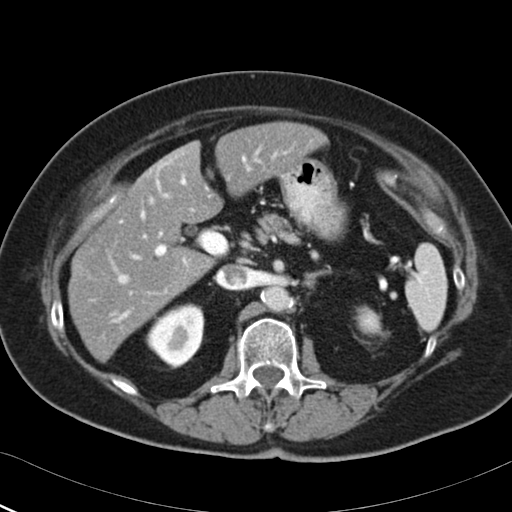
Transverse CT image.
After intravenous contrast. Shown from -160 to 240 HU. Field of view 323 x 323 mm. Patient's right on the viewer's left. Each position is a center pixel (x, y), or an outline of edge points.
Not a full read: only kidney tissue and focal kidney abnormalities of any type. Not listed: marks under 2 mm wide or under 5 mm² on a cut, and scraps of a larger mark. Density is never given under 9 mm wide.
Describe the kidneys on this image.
Right kidney tissue: outline (188, 305) (193, 305) (198, 308) (203, 316) (204, 330) (202, 335) (202, 341) (200, 342) (197, 350) (189, 359) (181, 365) (173, 365) (168, 363) (163, 357) (155, 351) (150, 344) (150, 333) (154, 326) (168, 313), cut through its upper third. Left kidney tissue: outline (366, 311) (372, 311) (376, 313) (379, 318) (380, 321) (379, 328) (374, 333) (365, 333) (362, 330) (360, 320) (363, 313), cut through its upper third.
No focal abnormality is marked in either kidney on this image.